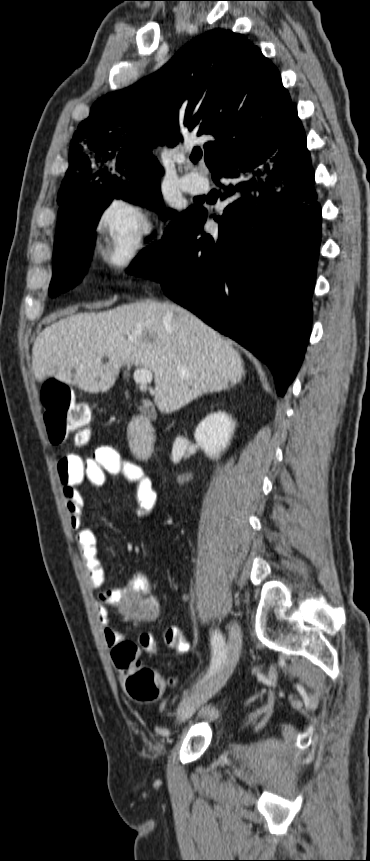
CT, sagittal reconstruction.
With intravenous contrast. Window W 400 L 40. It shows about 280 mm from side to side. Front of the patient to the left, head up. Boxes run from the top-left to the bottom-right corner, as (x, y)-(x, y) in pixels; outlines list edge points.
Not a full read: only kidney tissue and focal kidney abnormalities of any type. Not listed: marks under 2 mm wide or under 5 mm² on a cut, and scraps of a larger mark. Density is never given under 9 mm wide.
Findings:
Right kidney tissue: outline (217, 412) (223, 412) (234, 420) (235, 432) (223, 455) (219, 459) (211, 459) (200, 447) (198, 447) (195, 441) (195, 430) (207, 416) (210, 414) (215, 414).
The right kidney shows no marked lesion here.